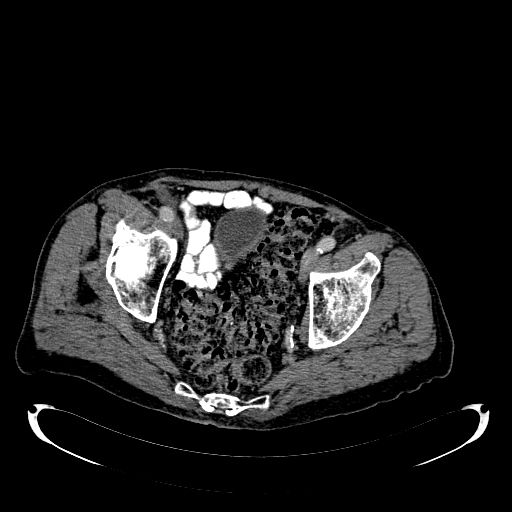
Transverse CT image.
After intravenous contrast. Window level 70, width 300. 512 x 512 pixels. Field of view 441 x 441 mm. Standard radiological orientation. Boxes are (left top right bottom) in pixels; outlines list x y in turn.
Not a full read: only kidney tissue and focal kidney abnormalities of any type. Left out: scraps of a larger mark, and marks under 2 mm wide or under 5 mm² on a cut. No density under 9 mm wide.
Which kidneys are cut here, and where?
No kidney is on this slice, which lies roughly 10 cm below the level of the kidneys.
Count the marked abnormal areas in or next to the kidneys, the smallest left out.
None.